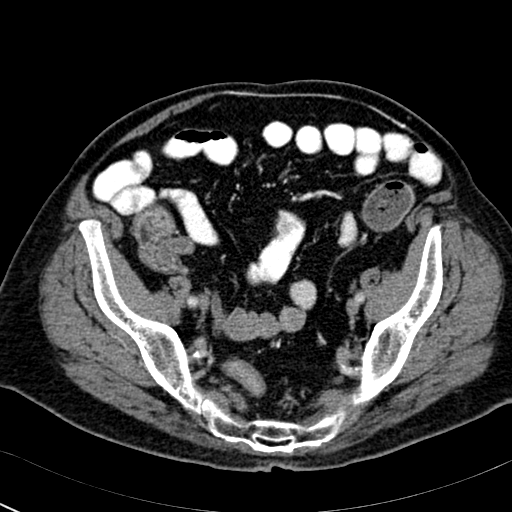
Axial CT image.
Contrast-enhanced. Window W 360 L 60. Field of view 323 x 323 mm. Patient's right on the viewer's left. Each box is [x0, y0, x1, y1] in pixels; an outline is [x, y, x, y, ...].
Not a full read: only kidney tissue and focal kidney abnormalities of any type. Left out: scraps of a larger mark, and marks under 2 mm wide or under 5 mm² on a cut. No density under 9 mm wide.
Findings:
No kidney is on this slice, which lies about 10 cm below the level of the kidneys.